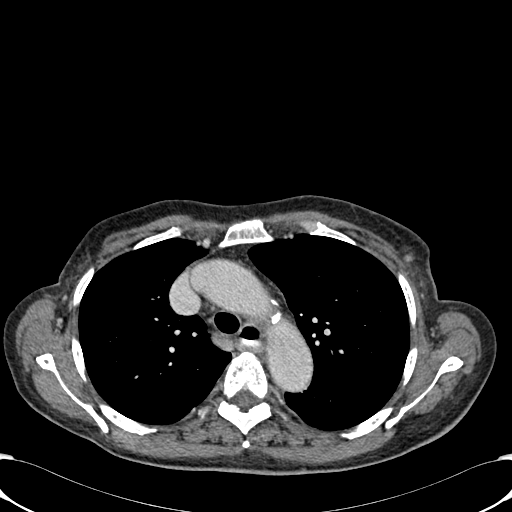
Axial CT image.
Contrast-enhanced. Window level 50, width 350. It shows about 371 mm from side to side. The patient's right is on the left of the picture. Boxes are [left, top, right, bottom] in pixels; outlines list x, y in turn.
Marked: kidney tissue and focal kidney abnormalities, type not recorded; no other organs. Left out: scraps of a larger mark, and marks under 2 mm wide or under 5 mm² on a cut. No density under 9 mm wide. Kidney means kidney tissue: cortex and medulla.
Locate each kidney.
The slice lies above the level of the kidneys, by roughly 21 cm; no kidney tissue is cut.
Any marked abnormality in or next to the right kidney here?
No.
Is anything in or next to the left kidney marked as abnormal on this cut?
No.